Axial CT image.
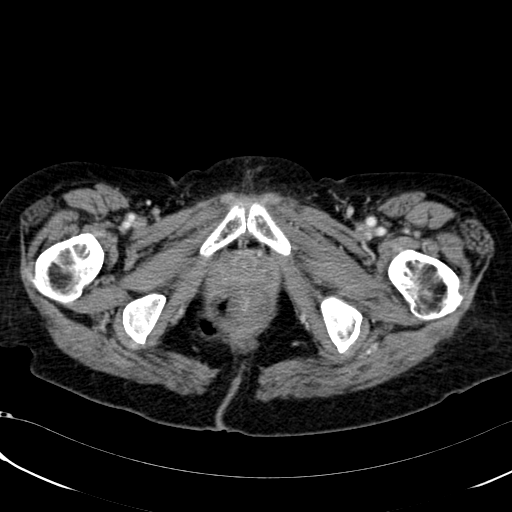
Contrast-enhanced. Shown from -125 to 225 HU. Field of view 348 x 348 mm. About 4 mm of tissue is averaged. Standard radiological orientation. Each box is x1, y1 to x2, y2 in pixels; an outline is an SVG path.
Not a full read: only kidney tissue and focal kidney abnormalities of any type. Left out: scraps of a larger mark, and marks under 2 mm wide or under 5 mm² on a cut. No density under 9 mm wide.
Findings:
This slice is about 19 cm below the level of the kidneys and shows no kidney.